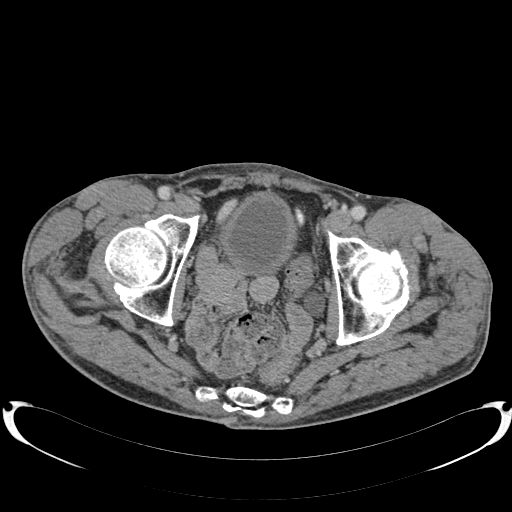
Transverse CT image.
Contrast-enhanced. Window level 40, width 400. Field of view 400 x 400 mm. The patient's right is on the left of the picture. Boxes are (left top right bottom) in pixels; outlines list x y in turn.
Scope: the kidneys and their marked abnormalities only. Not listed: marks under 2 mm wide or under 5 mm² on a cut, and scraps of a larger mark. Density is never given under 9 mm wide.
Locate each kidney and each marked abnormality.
The slice lies below the level of the kidneys, by about 13 cm; no kidney tissue is cut.